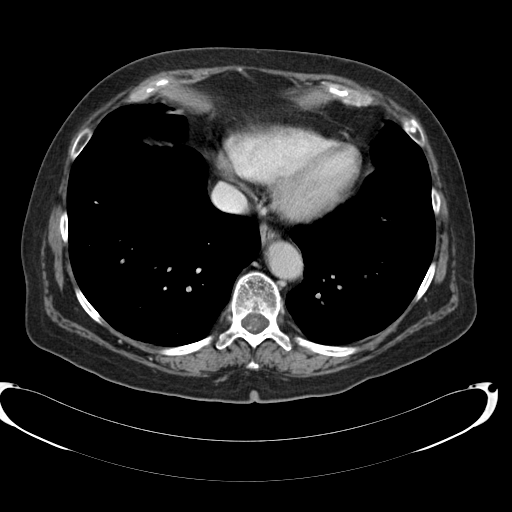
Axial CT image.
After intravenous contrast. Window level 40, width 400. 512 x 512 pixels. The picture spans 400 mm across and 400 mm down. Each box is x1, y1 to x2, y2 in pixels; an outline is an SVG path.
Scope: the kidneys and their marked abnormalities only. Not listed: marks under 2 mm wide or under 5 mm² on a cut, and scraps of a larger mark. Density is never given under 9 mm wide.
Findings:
This slice is roughly 7 cm above the level of the kidneys and shows no kidney.